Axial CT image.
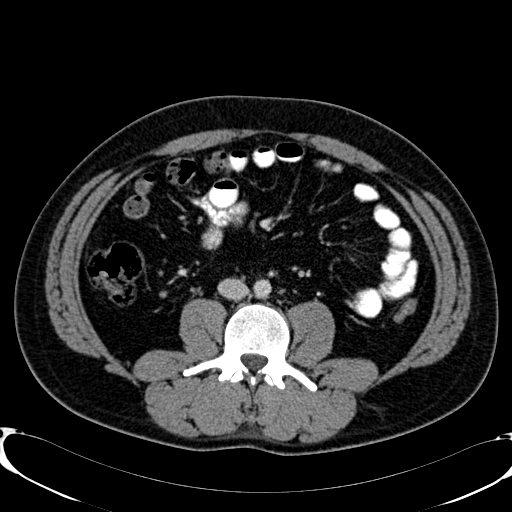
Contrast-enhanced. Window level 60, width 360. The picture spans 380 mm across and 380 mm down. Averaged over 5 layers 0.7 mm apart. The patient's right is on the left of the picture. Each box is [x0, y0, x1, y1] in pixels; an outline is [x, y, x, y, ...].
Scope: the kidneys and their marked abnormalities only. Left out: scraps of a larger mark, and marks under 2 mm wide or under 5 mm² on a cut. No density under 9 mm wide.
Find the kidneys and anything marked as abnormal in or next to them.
The slice lies below the level of the kidneys, by roughly 3 cm; no kidney tissue is cut.